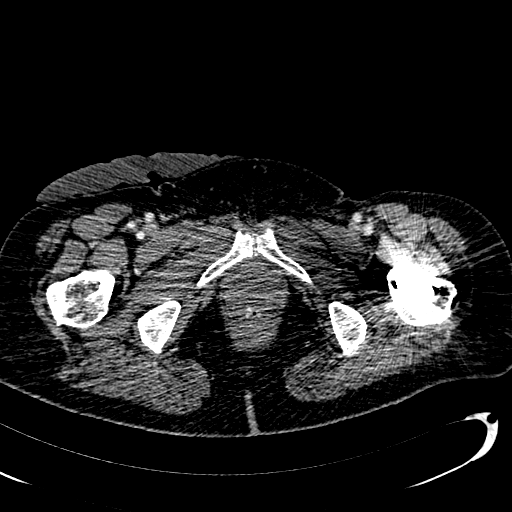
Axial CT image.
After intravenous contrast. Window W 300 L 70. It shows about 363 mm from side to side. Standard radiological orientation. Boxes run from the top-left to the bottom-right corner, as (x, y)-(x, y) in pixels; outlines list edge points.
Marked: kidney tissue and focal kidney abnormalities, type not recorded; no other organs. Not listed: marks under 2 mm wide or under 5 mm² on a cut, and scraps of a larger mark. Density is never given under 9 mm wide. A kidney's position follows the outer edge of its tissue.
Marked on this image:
This slice is roughly 17 cm below the level of the kidneys and shows no kidney.